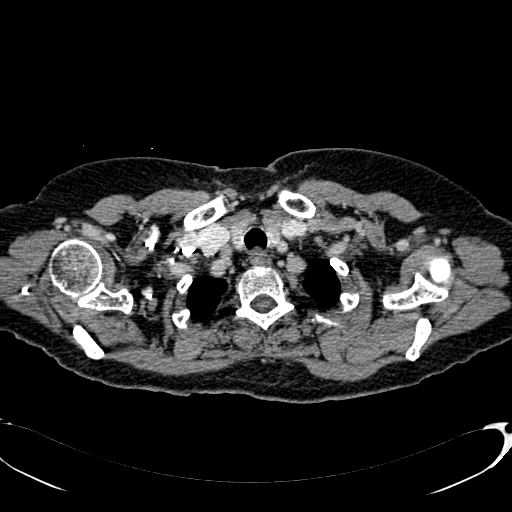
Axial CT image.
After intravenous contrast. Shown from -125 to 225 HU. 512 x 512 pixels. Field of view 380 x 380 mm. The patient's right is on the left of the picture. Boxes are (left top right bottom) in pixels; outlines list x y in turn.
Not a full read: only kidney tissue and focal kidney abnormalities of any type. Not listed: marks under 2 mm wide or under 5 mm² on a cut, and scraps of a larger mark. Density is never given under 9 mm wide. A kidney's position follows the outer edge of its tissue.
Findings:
The slice lies above the level of the kidneys, by about 25 cm; no kidney tissue is cut.